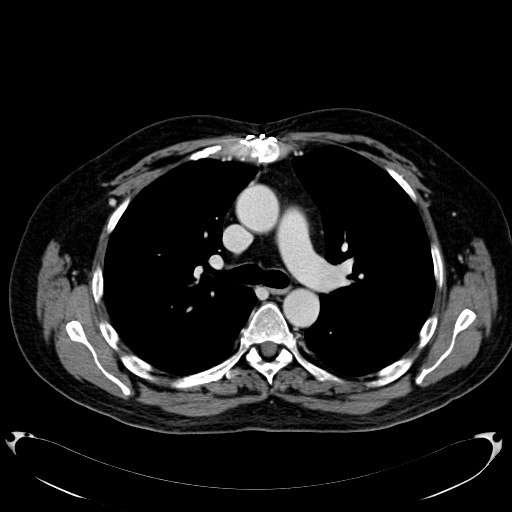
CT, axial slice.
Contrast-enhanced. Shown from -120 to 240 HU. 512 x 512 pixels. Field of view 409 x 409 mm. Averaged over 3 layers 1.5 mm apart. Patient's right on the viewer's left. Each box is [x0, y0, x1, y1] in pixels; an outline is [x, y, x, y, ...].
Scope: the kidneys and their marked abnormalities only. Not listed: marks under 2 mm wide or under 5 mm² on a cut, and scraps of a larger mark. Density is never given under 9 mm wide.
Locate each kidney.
This slice is roughly 15 cm above the level of the kidneys and shows no kidney.
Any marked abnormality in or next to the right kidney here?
No.
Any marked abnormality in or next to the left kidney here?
No.